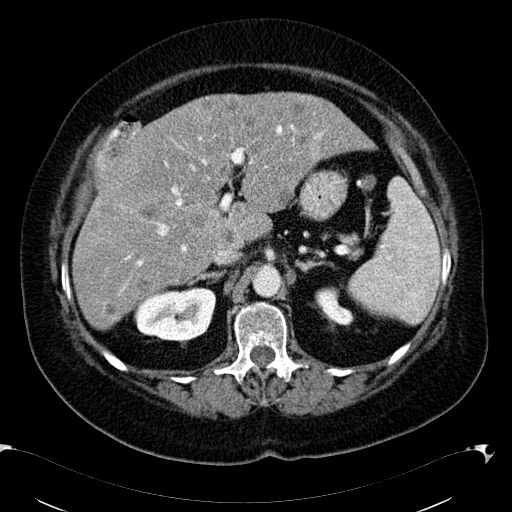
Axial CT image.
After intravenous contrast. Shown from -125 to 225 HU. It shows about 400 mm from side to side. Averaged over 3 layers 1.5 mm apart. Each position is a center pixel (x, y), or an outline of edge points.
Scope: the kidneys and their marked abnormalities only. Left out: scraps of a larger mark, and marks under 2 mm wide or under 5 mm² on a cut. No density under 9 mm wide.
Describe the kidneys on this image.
Right kidney tissue: outline (193, 289) (210, 290) (216, 298) (214, 314) (212, 315) (211, 323) (207, 327) (206, 332) (193, 339) (167, 340) (160, 339) (155, 335) (143, 334) (138, 328) (138, 311) (140, 310) (143, 303) (147, 300) (157, 296) (163, 296) (164, 294) (171, 292) (185, 292). Left kidney tissue: outline (324, 291) (334, 292) (335, 293) (335, 299) (337, 300) (338, 304) (351, 314) (352, 319) (348, 324) (346, 325) (339, 324) (336, 321) (330, 319) (325, 314) (323, 308) (320, 306) (319, 302) (317, 301) (317, 294), cut through its upper pole.
No focal abnormality is marked in either kidney on this image.